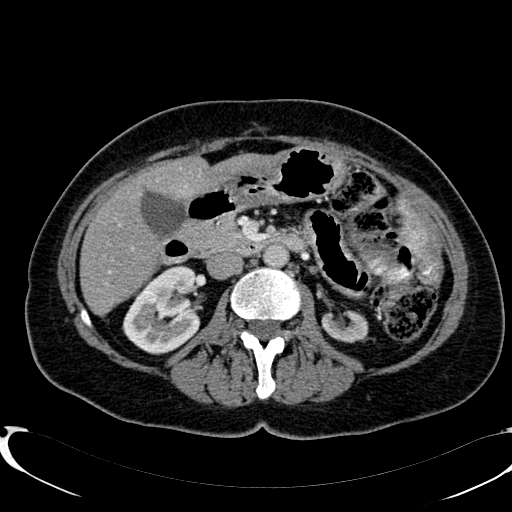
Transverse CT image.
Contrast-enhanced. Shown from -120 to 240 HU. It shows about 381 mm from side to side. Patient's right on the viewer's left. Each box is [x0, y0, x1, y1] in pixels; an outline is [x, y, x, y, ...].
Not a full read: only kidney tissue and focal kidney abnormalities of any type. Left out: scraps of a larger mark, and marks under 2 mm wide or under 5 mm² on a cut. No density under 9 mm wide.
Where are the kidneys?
Right kidney tissue: [121, 264, 201, 355]; the slice crosses its mid portion. Left kidney [320, 308, 370, 345]; the slice crosses its lower pole.
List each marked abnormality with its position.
No focal abnormality is marked in either kidney on this image.